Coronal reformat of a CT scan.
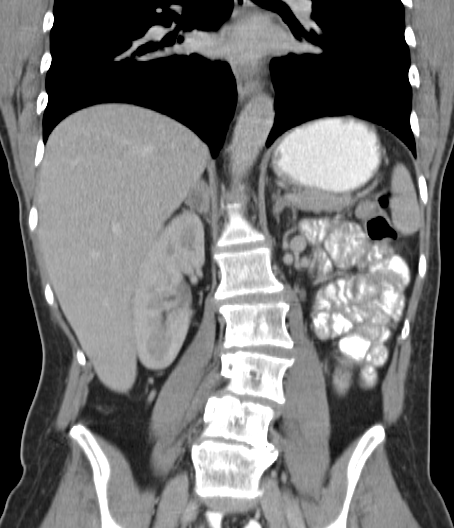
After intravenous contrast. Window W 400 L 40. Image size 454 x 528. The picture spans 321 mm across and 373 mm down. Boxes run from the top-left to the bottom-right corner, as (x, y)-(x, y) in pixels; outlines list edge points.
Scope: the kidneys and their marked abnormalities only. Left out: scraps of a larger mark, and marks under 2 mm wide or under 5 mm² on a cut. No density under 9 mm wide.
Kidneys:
The right renal parenchyma is at (129, 211)-(207, 373). No left kidney on this image.
The right kidney shows no marked focal abnormality here.